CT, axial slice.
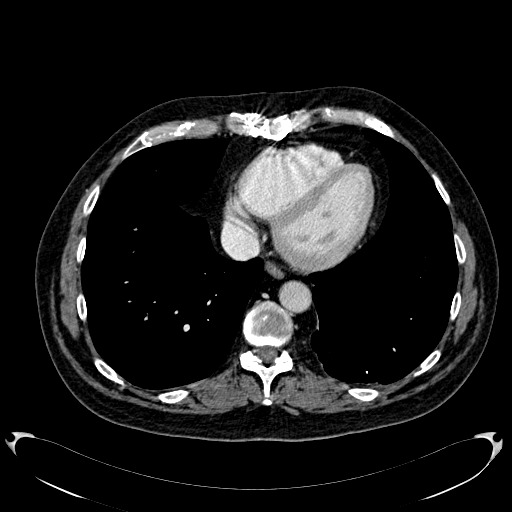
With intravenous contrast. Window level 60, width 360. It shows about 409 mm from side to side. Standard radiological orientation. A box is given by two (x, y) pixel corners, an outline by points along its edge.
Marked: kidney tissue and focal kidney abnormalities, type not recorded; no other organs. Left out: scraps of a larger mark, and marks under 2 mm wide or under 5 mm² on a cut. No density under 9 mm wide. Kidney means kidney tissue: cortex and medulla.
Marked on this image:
No kidney is on this slice, which lies roughly 4 cm above the level of the kidneys.